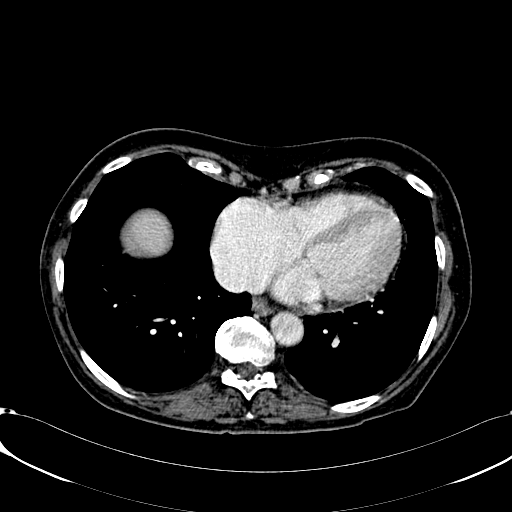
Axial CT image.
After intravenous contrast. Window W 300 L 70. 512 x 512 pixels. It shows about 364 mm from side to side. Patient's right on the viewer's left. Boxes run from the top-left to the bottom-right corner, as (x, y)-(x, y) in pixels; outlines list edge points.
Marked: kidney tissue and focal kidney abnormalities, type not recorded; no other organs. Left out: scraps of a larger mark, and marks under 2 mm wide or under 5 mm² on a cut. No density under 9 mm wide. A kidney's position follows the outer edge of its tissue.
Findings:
The slice lies above the level of the kidneys, by about 10 cm; no kidney tissue is cut.